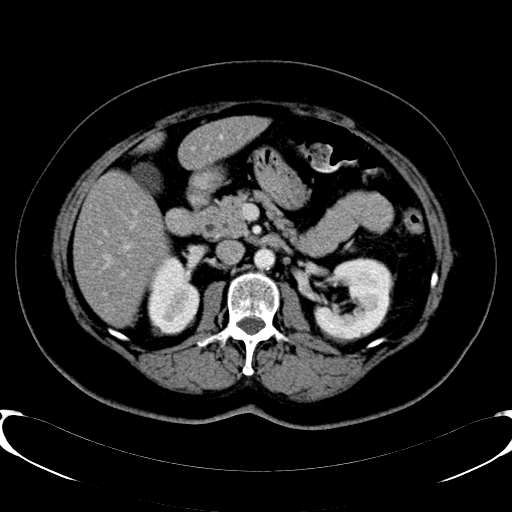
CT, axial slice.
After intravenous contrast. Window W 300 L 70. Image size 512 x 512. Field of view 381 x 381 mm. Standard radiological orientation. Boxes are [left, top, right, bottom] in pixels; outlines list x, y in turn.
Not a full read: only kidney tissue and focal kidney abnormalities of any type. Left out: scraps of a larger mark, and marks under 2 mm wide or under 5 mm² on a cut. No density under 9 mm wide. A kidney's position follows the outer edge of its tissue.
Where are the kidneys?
Right kidney [147, 256, 201, 336]. Left kidney [314, 258, 392, 345].
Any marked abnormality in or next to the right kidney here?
Yes. 10 mm abnormality of the right kidney, posterior part, at [150, 324, 163, 338].
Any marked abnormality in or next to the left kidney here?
Yes. Left renal abnormality, at [360, 332, 365, 337]; smaller than 5 mm in this plane.